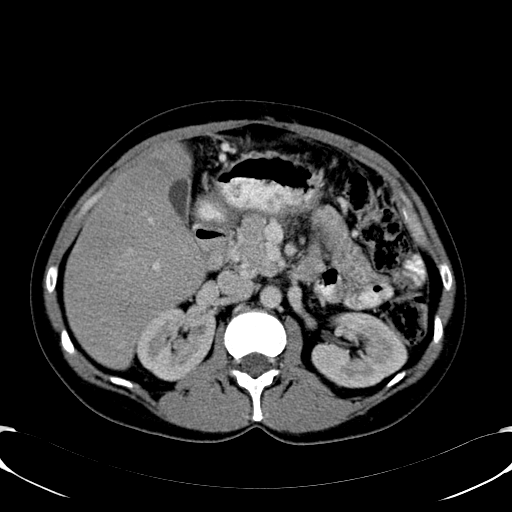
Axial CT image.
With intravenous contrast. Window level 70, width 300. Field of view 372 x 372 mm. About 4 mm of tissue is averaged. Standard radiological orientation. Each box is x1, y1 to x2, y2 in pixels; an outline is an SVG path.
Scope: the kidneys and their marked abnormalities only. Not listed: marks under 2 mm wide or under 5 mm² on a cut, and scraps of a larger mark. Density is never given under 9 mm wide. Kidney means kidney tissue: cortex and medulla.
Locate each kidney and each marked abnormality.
Right kidney x1=136 y1=305 x2=218 y2=384. Left kidney tissue: x1=310 y1=310 x2=409 y2=390, at the level of its middle third.
No focal abnormality is marked in either kidney on this image.